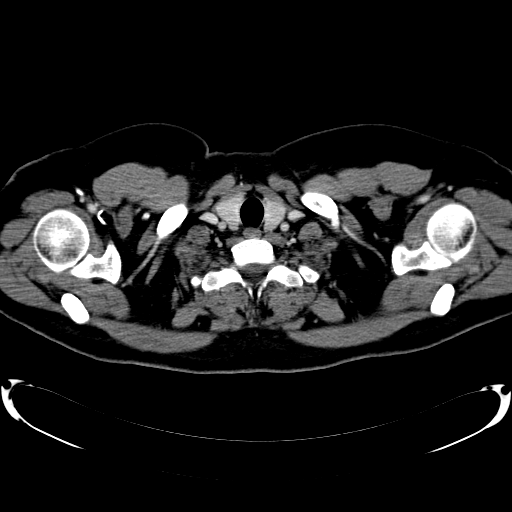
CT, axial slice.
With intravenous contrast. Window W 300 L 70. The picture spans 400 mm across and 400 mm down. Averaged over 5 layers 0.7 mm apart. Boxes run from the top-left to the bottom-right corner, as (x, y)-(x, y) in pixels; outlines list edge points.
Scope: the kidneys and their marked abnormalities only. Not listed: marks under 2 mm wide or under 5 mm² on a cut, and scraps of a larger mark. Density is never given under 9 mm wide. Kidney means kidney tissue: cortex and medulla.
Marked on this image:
No kidney is on this slice, which lies roughly 29 cm above the level of the kidneys.